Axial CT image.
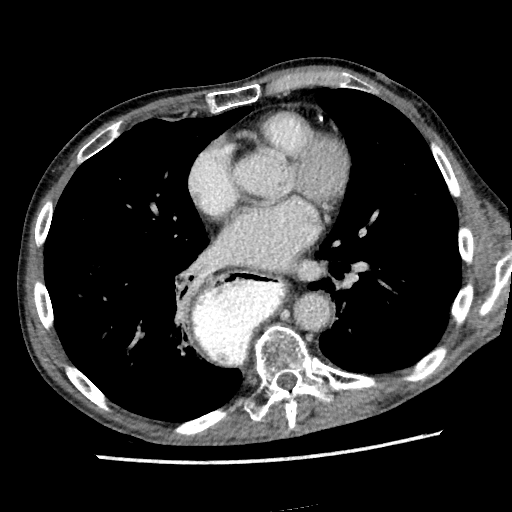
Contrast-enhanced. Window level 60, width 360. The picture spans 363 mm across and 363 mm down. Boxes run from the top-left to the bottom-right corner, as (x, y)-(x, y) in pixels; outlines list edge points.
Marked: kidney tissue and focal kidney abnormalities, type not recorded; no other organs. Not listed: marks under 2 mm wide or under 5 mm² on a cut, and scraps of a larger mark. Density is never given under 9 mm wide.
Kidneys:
This slice is roughly 7 cm above the level of the kidneys and shows no kidney.